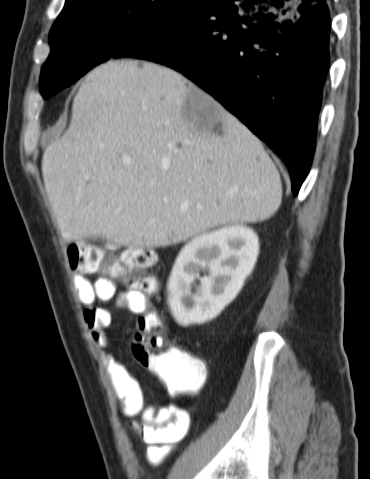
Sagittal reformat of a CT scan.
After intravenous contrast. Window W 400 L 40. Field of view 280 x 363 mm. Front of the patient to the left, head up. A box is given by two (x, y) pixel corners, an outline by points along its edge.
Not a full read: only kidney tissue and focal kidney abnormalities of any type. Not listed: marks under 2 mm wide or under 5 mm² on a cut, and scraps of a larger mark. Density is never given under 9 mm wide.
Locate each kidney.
The right renal parenchyma is at (166, 222)-(261, 328).
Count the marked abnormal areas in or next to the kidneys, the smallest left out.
One.
- Right renal focal abnormality, at (182, 297)-(196, 309); seen only at its margin on this cut.